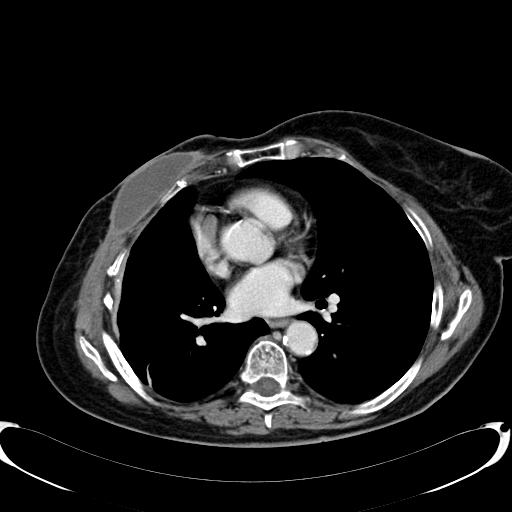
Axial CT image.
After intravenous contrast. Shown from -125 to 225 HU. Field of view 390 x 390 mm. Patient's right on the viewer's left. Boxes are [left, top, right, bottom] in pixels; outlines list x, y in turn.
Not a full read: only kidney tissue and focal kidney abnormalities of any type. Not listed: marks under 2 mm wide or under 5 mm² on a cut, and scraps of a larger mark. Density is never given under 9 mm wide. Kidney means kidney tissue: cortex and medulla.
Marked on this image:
No kidney is on this slice, which lies roughly 13 cm above the level of the kidney.